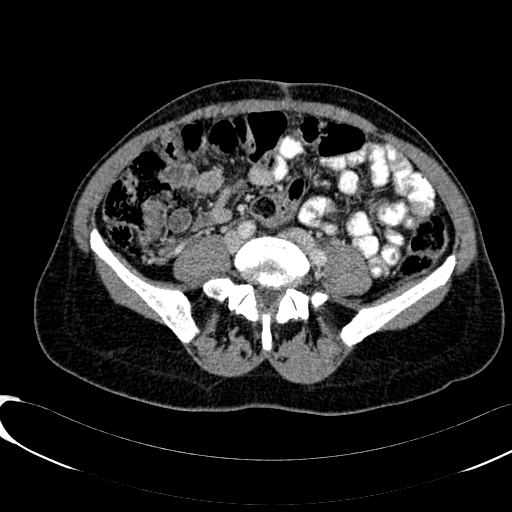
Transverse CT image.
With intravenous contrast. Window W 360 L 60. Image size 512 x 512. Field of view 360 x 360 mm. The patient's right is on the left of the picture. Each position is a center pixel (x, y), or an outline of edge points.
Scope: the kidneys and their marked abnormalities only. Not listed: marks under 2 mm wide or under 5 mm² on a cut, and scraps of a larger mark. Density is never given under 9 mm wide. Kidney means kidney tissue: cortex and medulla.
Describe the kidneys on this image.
No kidney is on this slice, which lies roughly 3 cm below the level of the kidneys.